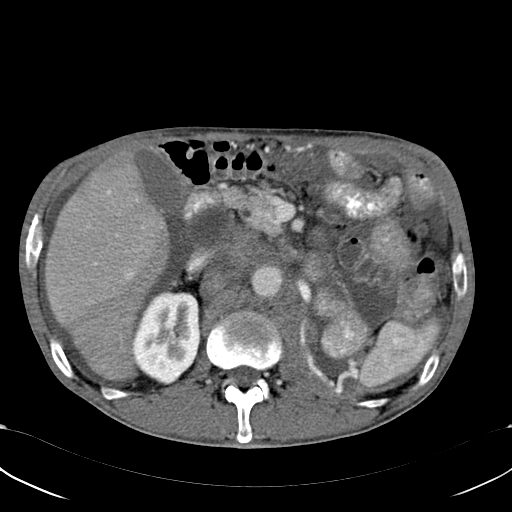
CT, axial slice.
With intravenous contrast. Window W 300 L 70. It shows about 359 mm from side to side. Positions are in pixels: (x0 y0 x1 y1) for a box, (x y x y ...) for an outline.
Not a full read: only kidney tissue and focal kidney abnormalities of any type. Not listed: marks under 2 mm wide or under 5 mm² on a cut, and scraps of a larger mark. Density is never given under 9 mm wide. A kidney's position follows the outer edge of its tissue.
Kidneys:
Right kidney (131 292 202 385), at the level of its upper pole. There is no left kidney.
The right kidney shows no marked focal abnormality here.